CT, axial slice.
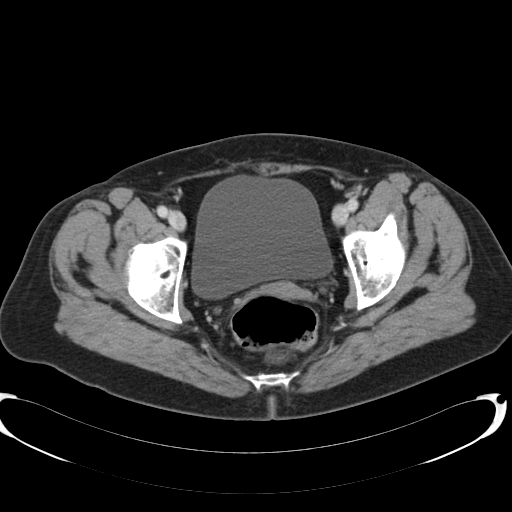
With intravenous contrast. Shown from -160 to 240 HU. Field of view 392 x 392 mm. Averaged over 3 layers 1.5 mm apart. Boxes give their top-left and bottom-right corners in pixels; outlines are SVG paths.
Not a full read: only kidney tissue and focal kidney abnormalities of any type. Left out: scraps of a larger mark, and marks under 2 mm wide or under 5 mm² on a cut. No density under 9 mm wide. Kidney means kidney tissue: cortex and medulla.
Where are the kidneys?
No kidney is on this slice, which lies roughly 15 cm below the level of the kidneys.
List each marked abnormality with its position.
None.